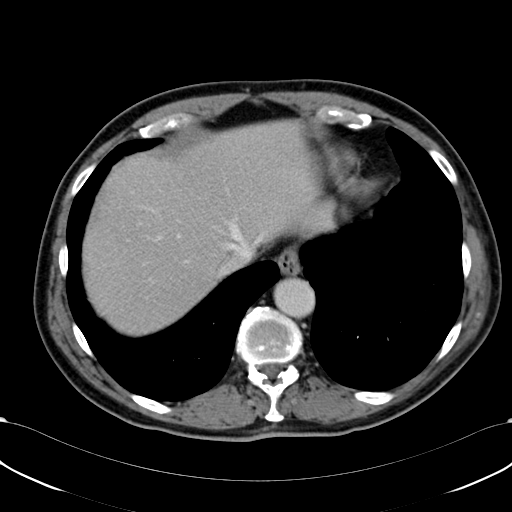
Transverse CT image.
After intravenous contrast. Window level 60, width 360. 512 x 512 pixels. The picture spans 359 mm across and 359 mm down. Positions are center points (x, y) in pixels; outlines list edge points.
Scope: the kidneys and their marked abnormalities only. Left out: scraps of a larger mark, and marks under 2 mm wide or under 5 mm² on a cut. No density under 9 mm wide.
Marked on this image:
The slice lies above the level of the kidneys, by roughly 6 cm; no kidney tissue is cut.